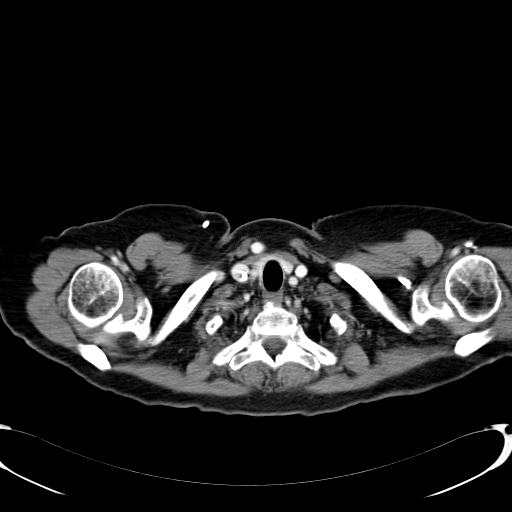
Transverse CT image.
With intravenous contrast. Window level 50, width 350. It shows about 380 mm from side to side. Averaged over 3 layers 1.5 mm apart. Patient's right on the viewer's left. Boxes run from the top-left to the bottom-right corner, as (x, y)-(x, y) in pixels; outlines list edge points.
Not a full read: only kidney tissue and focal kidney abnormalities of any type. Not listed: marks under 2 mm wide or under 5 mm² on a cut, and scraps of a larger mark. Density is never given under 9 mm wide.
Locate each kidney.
No kidney is on this slice, which lies about 25 cm above the level of the kidneys.
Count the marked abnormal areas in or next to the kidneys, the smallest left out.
None.